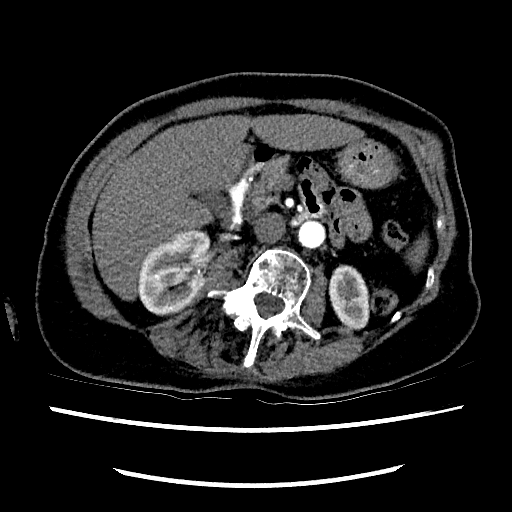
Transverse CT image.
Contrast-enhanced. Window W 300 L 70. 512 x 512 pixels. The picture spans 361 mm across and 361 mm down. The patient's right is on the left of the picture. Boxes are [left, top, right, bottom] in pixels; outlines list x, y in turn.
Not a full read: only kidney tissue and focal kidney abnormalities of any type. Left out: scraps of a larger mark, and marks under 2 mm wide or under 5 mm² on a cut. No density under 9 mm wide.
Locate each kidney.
Right kidney tissue: [137, 230, 212, 316]; the slice crosses its interpolar region. Left kidney [328, 264, 371, 331], cut through its lower pole.
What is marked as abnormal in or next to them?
No focal abnormality is recorded in either kidney on this cut.